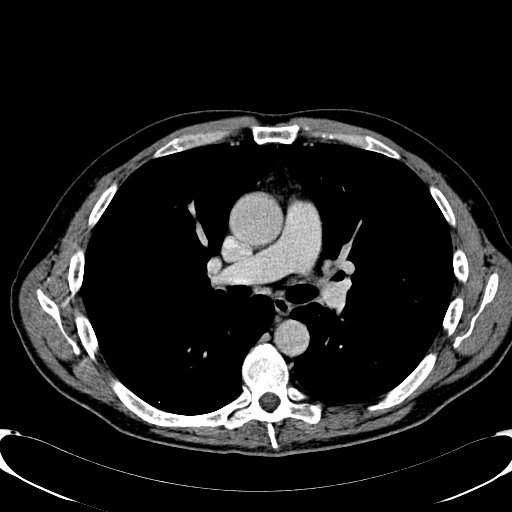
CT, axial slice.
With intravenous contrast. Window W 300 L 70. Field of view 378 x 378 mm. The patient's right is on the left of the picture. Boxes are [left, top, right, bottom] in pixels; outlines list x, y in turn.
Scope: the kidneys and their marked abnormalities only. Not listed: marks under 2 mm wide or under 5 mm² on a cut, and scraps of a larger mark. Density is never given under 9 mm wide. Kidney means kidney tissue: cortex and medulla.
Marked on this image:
The slice lies above the level of the kidney, by about 16 cm; no kidney tissue is cut.